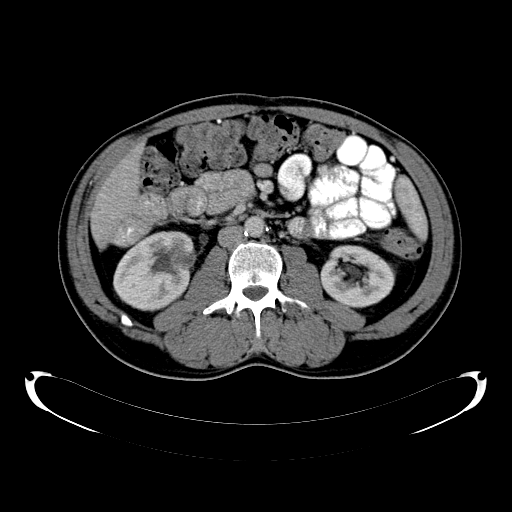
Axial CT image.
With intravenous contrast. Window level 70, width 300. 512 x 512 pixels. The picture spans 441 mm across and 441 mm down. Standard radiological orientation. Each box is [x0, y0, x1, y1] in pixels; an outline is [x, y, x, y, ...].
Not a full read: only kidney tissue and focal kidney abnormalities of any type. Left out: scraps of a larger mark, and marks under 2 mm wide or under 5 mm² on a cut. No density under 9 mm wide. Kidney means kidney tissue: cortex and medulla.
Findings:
Right kidney tissue: outline [160, 232, 179, 232, 187, 235, 193, 243, 195, 259, 188, 271, 187, 285, 185, 290, 177, 300, 173, 301, 169, 305, 158, 309, 140, 309, 130, 305, 120, 297, 114, 289, 113, 279, 117, 268, 125, 255, 139, 242]. Left kidney tissue: outline [342, 245, 365, 247, 368, 250, 377, 254, 391, 267, 392, 272, 395, 275, 395, 283, 390, 293, 383, 300, 372, 305, 368, 305, 367, 307, 352, 308, 334, 300, 327, 294, 322, 282, 322, 269, 326, 261, 330, 258, 330, 254, 334, 248].
No abnormality is recorded in either kidney on this cut.